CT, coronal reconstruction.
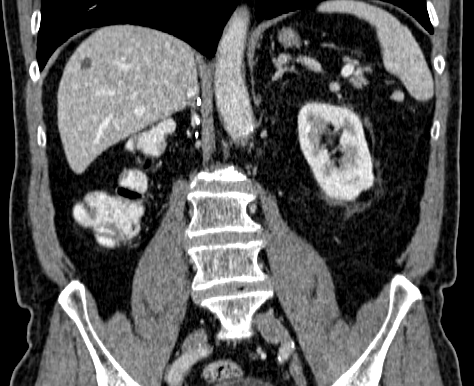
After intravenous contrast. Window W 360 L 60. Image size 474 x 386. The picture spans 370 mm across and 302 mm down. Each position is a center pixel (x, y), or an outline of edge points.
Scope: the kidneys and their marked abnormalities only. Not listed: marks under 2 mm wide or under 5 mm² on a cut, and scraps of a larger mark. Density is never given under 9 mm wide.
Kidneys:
The right kidney is absent. Left kidney tissue: outline (307, 102) (322, 102) (329, 103) (336, 107) (348, 107) (354, 111) (361, 119) (363, 133) (365, 135) (367, 146) (369, 148) (371, 155) (372, 171) (374, 173) (374, 185) (365, 192) (360, 194) (351, 202) (338, 202) (336, 200) (333, 200) (324, 192) (322, 192) (317, 184) (314, 173) (309, 166) (305, 158) (305, 155) (302, 152) (298, 135) (298, 115) (301, 108).